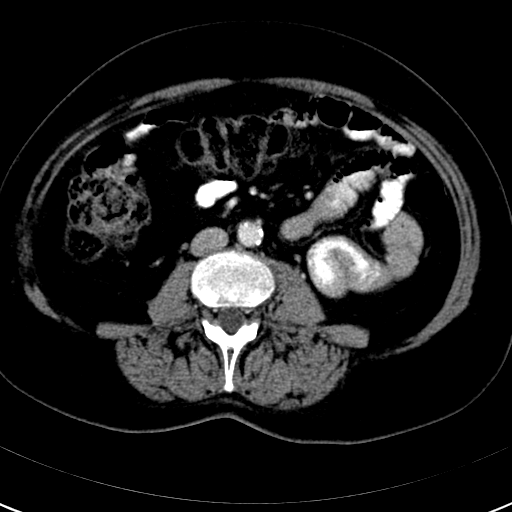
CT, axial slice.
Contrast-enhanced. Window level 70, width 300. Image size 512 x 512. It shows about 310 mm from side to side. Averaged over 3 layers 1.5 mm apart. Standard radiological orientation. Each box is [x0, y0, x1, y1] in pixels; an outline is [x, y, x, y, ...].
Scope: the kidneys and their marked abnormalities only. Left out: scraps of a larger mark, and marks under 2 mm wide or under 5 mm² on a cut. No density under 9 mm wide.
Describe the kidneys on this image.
No kidney is on this slice, which lies less than 3 cm below the level of the kidneys.